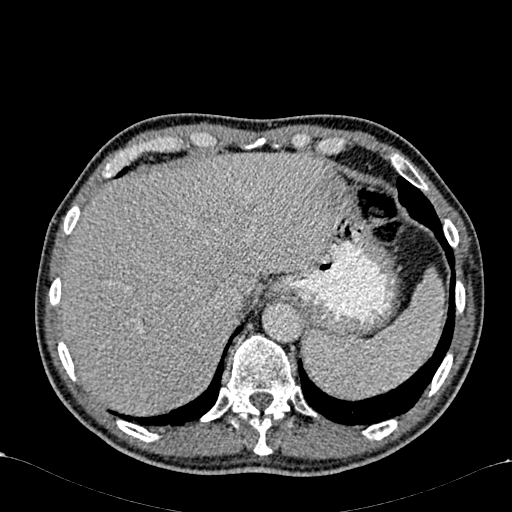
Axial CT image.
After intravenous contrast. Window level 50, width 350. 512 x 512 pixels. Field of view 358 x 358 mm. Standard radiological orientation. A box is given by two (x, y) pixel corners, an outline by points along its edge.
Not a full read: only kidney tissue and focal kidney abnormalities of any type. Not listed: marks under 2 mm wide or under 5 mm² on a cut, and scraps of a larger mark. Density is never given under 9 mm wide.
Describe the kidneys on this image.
The slice lies above the level of the kidney, by about 3 cm; no kidney tissue is cut.